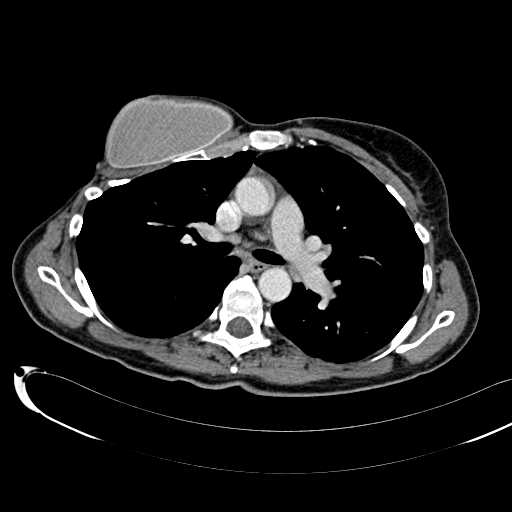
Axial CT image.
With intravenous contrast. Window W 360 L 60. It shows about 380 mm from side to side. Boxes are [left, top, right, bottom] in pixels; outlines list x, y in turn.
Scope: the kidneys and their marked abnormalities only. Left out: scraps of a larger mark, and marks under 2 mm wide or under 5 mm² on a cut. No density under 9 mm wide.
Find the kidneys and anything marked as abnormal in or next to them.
The slice lies above the level of the kidneys, by about 14 cm; no kidney tissue is cut.